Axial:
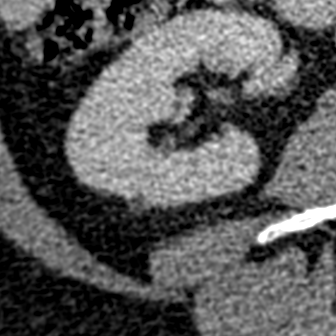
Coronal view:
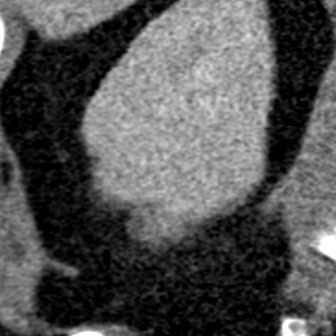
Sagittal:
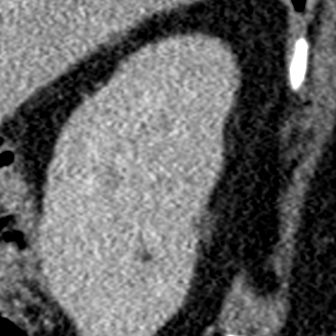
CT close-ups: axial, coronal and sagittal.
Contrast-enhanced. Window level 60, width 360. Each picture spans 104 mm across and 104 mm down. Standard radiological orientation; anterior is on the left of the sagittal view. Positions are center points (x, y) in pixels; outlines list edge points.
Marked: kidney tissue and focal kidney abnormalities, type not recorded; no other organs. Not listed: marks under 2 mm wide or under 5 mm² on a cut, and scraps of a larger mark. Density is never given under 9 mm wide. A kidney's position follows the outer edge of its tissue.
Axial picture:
Right kidney tissue: outline (195, 11) (236, 11) (241, 14) (261, 16) (273, 26) (273, 31) (276, 34) (276, 50) (261, 66) (247, 66) (244, 68) (238, 66) (216, 66) (212, 59) (201, 59) (191, 64) (186, 64) (175, 75) (173, 87) (170, 92) (168, 109) (152, 122) (147, 132) (147, 141) (162, 152) (192, 150) (203, 147) (206, 141) (213, 139) (215, 133) (223, 131) (228, 124) (235, 124) (254, 143) (254, 176) (241, 186) (230, 188) (227, 193) (206, 193) (193, 198) (182, 198) (177, 203) (155, 203) (150, 198) (145, 198) (141, 195) (116, 195) (114, 193) (107, 193) (99, 188) (94, 188) (89, 183) (83, 181) (70, 168) (68, 156) (65, 151) (65, 139) (68, 135) (68, 129) (75, 110) (92, 83) (123, 59) (132, 45) (143, 35) (151, 33) (153, 35) (156, 31) (171, 25) (173, 21) (184, 18), at the level of its mid portion.
| Finding and side | Description | Size on this cut | Attenuation | Position |
|---|---|---|---|---|
| focal lesion, right kidney | posterior part | 5 x 4 mm | - | center (137, 204) |
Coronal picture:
Right kidney tissue: outline (181, 0) (259, 0) (259, 5) (268, 25) (269, 57) (277, 70) (266, 91) (266, 114) (261, 133) (261, 164) (252, 182) (241, 190) (229, 203) (219, 205) (201, 213) (183, 212) (172, 218) (159, 218) (149, 211) (120, 198) (109, 188) (106, 181) (108, 166) (87, 142) (86, 117) (92, 103) (103, 86) (138, 37).
| Finding and side | Description | Size on this cut | Attenuation | Position |
|---|---|---|---|---|
| focal lesion, right kidney | - | 6 x 4 mm | - | center (137, 228) |
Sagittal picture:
Right kidney tissue: outline (173, 37) (217, 38) (230, 56) (229, 70) (233, 82) (228, 105) (221, 118) (222, 144) (214, 185) (195, 224) (197, 244) (191, 269) (185, 288) (176, 306) (166, 323) (155, 335) (85, 335) (79, 325) (56, 295) (42, 259) (40, 250) (40, 223) (47, 179) (56, 156) (59, 142) (76, 113) (107, 85) (118, 69) (145, 51).
| Finding and side | Description | Size on this cut | Attenuation | Position |
|---|---|---|---|---|
| focal lesion, right kidney | posterior mid portion | 5 x 4 mm | - | center (202, 228) |
The focal lesion at center (137, 204) (axial), center (137, 228) (coronal) and center (202, 228) (sagittal) is one and the same: right kidney, posterior mid portion, 5 x 5 x 4 mm (transverse x AP x craniocaudal).